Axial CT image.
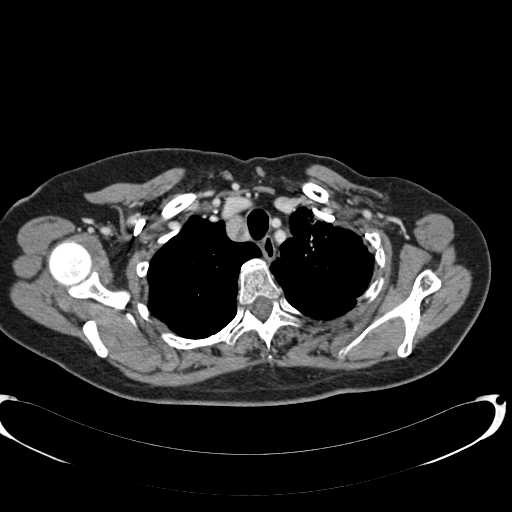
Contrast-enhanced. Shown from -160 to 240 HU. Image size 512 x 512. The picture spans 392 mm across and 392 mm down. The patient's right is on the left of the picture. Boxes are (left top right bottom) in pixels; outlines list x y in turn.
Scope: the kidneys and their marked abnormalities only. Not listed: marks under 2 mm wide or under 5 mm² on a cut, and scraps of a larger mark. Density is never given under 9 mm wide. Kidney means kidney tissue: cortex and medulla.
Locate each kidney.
The slice lies above the level of the kidneys, by about 23 cm; no kidney tissue is cut.
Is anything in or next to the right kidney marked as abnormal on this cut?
No.
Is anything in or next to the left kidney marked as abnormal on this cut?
No.